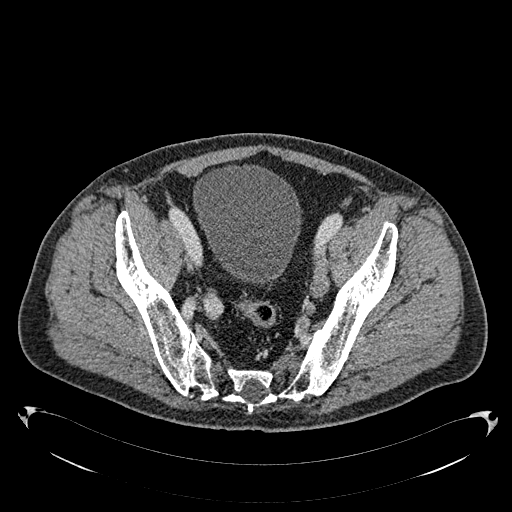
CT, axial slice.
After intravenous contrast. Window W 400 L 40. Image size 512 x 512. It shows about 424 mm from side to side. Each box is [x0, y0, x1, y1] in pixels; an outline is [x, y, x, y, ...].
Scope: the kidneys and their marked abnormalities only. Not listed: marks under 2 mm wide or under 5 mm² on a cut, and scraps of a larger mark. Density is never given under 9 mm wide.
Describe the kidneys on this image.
This slice is roughly 12 cm below the level of the kidney and shows no kidney.